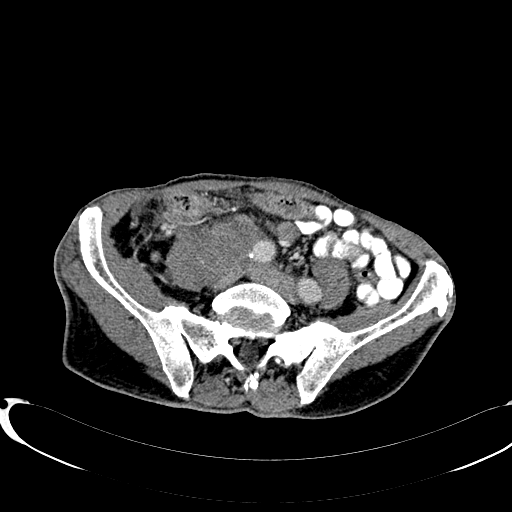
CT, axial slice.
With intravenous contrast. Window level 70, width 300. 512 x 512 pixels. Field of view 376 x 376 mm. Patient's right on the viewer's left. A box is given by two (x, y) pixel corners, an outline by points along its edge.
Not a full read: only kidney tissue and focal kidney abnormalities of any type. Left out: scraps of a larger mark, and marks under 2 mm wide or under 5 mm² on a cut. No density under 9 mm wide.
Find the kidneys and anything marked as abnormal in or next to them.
This slice is roughly 8 cm below the level of the kidneys and shows no kidney.